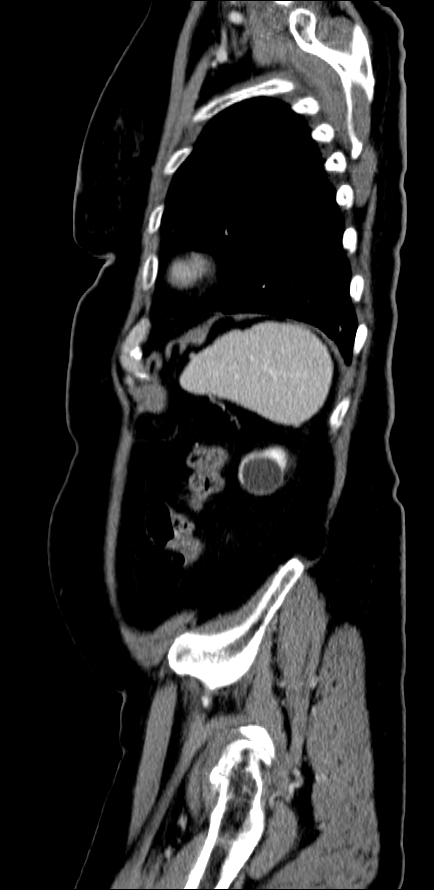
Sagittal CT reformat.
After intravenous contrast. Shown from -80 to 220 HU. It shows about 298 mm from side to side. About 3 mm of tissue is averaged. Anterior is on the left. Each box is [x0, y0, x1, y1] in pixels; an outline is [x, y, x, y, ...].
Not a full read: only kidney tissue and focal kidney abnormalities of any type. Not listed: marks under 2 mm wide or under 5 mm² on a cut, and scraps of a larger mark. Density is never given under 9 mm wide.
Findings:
Left kidney tissue: outline [265, 448, 280, 449, 286, 453, 287, 462, 286, 467, 284, 470, 275, 461, 267, 456, 255, 455, 244, 463, 243, 462, 243, 458, 246, 455].
The left kidney has a focal abnormality of 30 mm, at [240, 454, 285, 494]; attenuation near 5 HU, darker than the nearby kidney tissue (about 140 HU).